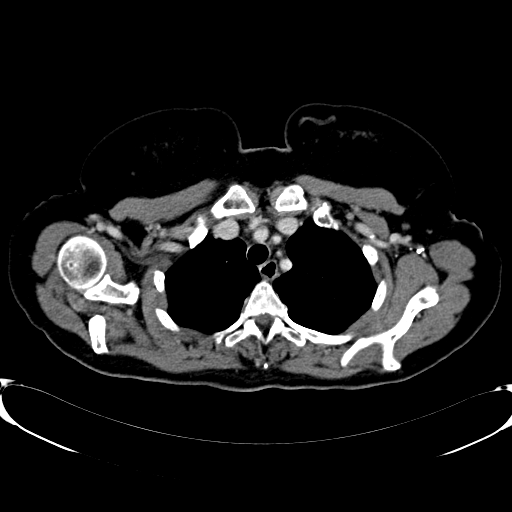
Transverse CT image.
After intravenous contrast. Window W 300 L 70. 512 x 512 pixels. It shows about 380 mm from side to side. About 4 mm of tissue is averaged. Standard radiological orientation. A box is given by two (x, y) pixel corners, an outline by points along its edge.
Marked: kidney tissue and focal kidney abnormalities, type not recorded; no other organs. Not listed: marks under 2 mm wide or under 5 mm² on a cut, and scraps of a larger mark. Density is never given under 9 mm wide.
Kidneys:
The slice lies above the level of the kidneys, by roughly 17 cm; no kidney tissue is cut.